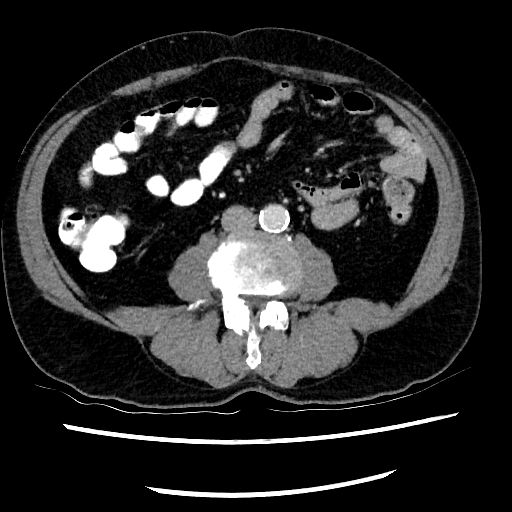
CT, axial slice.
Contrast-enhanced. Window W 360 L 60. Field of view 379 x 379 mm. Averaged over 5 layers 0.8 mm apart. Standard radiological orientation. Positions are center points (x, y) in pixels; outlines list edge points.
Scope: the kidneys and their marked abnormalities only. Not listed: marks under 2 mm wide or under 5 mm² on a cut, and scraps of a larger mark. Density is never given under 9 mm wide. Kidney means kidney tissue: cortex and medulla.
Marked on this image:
The slice lies below the level of the kidneys, by less than 3 cm; no kidney tissue is cut.